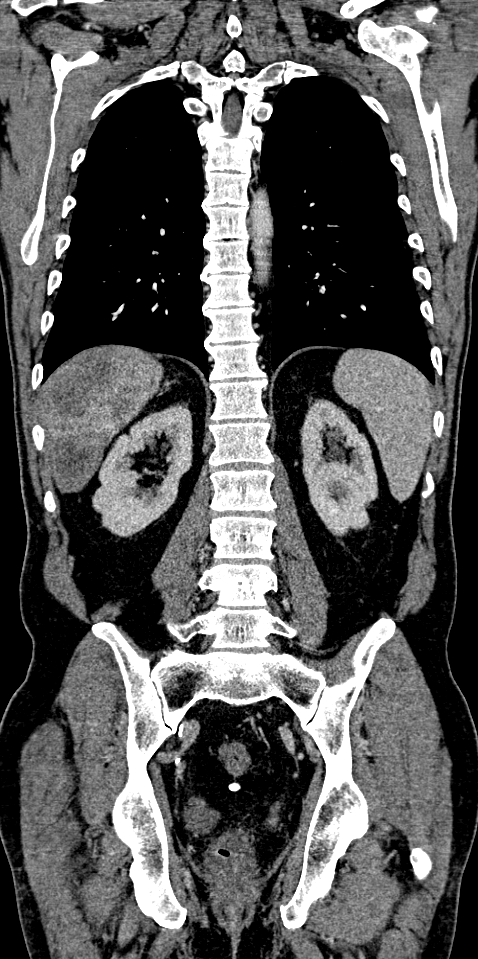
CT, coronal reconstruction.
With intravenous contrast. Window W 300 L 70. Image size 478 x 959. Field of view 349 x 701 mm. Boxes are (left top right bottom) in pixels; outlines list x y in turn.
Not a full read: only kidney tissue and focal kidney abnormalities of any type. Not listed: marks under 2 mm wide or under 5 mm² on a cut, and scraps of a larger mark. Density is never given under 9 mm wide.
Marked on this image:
Right kidney tissue: outline (179 404 182 404 183 407 189 411 190 417 192 419 192 460 190 466 181 479 178 481 177 493 167 510 156 521 149 525 144 531 138 532 130 537 121 537 104 524 103 514 95 510 93 506 93 499 95 494 103 484 100 480 100 472 104 461 118 438 124 434 128 434 130 432 130 429 135 424 145 418 146 416 155 412 160 412 171 406). Left kidney tissue: outline (316 400 328 400 340 409 342 409 357 427 360 433 364 435 371 448 372 458 374 461 377 476 378 495 374 501 367 507 367 524 361 528 352 528 343 535 335 534 324 524 311 501 311 498 309 496 308 484 304 475 304 465 302 463 304 456 304 452 302 450 302 428 304 426 308 410).
| Finding and side | Description | Size on this cut | Attenuation | Position |
|---|---|---|---|---|
| focal lesion, right kidney | only its edge is cut here | - | - | (147 442 156 451) |
No focal abnormality is marked in the left kidney on this image.